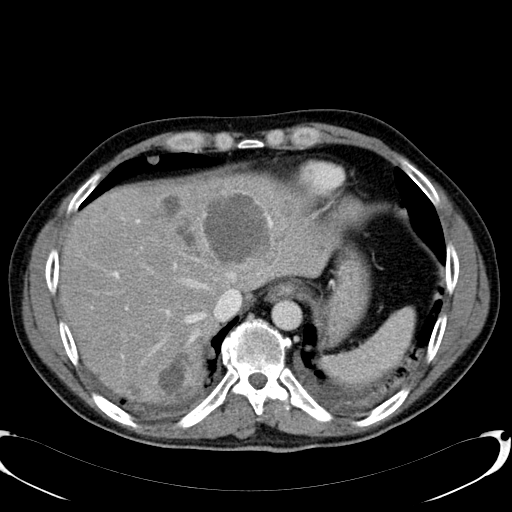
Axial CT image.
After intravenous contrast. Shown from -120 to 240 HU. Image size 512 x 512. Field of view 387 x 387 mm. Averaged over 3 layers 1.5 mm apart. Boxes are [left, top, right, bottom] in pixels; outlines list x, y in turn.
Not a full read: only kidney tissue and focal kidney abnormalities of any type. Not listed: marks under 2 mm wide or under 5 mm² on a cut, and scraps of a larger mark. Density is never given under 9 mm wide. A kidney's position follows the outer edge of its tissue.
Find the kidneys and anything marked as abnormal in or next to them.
No kidney is on this slice, which lies roughly 4 cm above the level of the kidney.